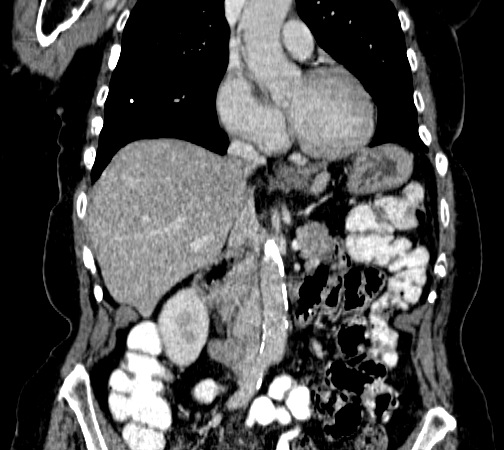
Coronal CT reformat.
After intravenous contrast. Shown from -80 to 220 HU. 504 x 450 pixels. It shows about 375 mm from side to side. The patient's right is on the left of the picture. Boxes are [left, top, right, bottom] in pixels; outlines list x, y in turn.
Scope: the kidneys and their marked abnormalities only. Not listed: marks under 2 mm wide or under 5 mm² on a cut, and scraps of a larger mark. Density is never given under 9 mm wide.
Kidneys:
The right renal parenchyma is at [158, 286, 211, 367]. No left kidney on this image.
No abnormality is recorded in the right kidney on this cut.